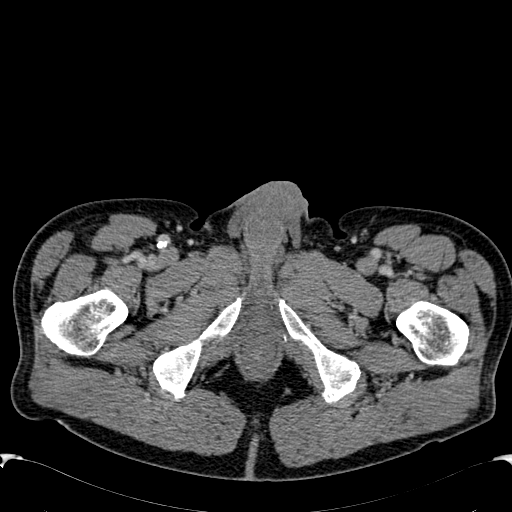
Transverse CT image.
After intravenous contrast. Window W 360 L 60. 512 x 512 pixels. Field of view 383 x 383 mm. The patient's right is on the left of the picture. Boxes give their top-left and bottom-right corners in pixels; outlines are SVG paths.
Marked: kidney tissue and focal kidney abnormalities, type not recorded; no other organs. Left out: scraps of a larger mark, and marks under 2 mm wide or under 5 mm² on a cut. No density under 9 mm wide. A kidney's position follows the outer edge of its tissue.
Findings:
The slice lies below the level of the kidneys, by roughly 22 cm; no kidney tissue is cut.